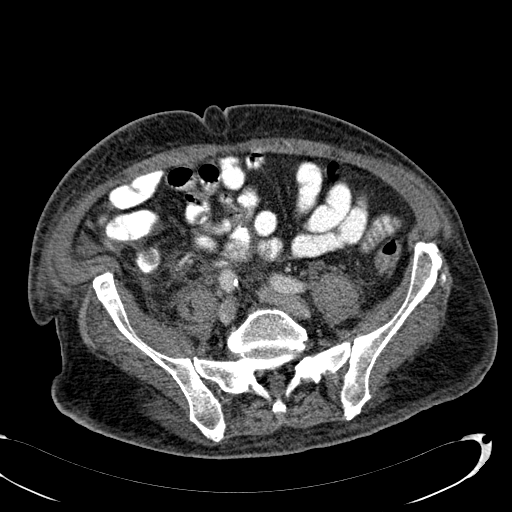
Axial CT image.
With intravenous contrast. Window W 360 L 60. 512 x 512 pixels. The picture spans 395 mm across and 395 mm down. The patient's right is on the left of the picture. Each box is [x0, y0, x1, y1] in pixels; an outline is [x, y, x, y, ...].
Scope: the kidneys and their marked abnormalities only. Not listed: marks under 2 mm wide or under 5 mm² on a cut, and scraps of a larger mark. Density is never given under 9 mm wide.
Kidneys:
No kidney is on this slice, which lies less than 3 cm below the level of the kidneys.